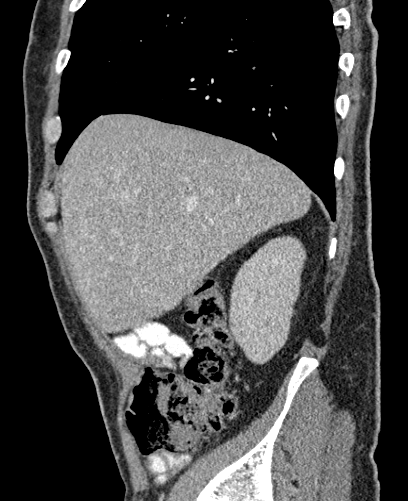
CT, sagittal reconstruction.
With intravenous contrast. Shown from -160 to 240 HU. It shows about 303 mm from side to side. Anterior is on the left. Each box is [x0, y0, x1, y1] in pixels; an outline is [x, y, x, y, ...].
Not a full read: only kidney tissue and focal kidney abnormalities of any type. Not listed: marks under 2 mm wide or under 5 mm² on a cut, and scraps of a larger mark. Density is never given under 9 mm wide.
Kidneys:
The right renal parenchyma is at [228, 237, 307, 366].